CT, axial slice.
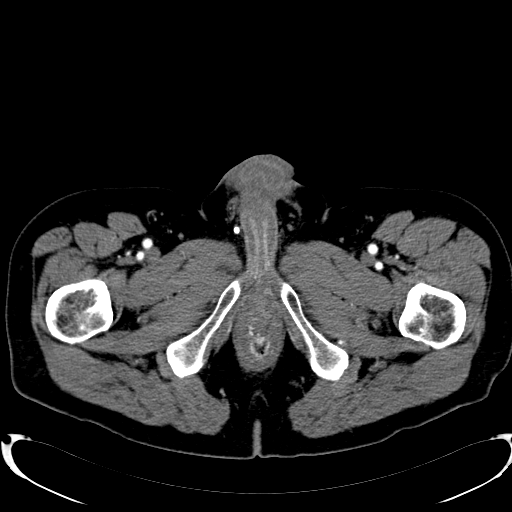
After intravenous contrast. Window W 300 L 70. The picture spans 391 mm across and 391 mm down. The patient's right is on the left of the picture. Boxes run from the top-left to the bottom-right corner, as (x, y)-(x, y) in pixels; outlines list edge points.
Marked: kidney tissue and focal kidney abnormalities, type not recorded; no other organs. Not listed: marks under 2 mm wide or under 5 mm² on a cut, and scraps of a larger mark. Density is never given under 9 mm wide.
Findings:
No kidney is on this slice, which lies roughly 22 cm below the level of the kidney.